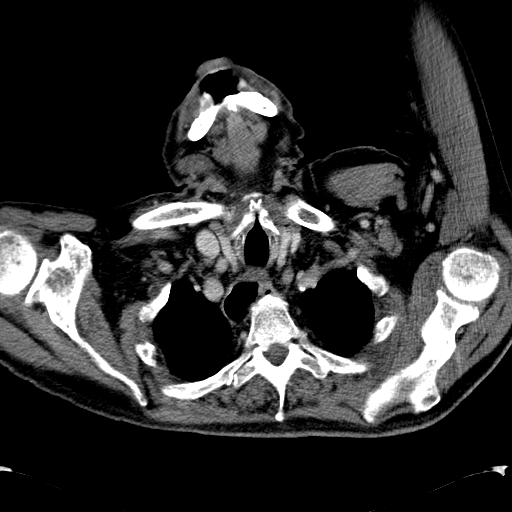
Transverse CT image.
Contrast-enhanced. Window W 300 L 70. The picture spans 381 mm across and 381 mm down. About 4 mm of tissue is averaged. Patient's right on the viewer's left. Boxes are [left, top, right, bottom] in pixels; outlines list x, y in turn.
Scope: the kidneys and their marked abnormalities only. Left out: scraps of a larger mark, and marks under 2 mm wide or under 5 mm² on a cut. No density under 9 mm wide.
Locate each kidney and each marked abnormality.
This slice is about 24 cm above the level of the kidneys and shows no kidney.